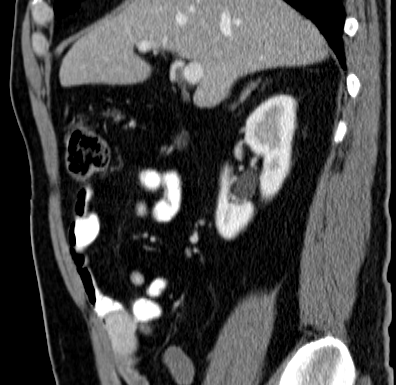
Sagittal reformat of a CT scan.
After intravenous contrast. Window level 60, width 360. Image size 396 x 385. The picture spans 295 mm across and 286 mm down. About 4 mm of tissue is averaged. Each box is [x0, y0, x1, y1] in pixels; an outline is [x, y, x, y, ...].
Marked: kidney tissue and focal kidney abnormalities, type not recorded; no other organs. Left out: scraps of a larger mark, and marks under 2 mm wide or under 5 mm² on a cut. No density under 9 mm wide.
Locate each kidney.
Right kidney tissue: in two parts, outline [225, 168, 229, 168, 231, 170, 232, 181, 231, 188, 229, 191, 230, 200, 233, 203, 249, 203, 252, 204, 254, 207, 254, 215, 251, 221, 236, 237, 231, 240, 226, 240, 221, 236, 216, 225, 216, 210, 221, 189, 221, 177] and outline [280, 93, 289, 95, 295, 101, 295, 129, 293, 142, 291, 145, 290, 168, 278, 193, 273, 197, 264, 197, 260, 183, 264, 167, 264, 161, 262, 157, 256, 155, 251, 150, 245, 141, 245, 125, 248, 119, 258, 107, 260, 107, 263, 103, 274, 95].
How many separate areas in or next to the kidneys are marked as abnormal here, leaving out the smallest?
None to list on this cut.